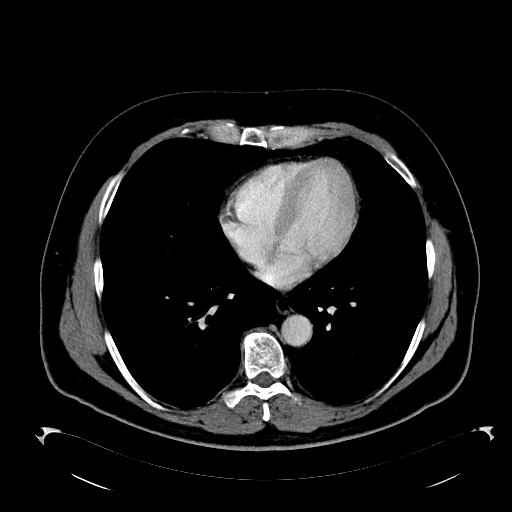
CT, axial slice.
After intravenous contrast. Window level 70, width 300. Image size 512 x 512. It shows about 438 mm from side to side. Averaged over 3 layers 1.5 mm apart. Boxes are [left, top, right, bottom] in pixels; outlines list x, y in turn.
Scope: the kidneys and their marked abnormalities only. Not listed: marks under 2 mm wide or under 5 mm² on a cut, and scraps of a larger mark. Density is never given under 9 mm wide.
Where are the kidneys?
The slice lies above the level of the kidneys, by roughly 11 cm; no kidney tissue is cut.
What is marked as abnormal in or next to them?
None.